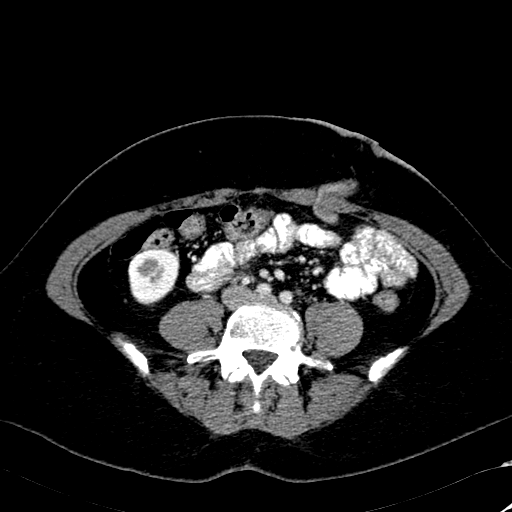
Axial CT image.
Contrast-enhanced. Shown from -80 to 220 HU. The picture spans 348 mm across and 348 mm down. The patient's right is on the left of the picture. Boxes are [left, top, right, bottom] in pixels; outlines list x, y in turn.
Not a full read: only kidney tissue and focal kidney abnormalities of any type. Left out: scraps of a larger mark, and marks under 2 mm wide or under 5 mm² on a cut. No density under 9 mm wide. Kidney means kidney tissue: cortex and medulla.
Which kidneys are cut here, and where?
Right kidney [126, 248, 181, 305], at the level of its lower pole. The left kidney is not seen on this cut.
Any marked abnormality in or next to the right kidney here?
No. The right kidney shows no marked abnormality here.
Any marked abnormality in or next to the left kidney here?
No.